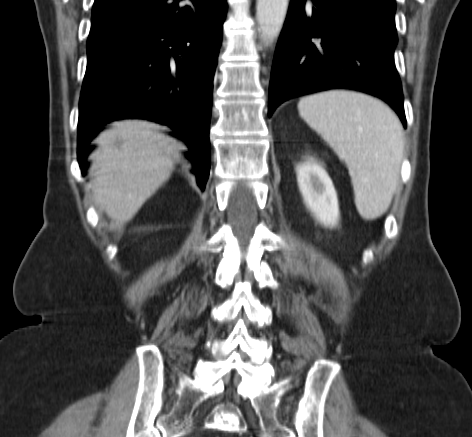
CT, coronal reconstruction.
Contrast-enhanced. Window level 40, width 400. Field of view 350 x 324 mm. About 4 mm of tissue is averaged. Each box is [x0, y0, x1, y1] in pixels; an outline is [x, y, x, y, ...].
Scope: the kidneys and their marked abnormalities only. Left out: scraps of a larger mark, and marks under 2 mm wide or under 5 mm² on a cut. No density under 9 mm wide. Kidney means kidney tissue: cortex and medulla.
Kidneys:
The right kidney is not seen on this cut. Left kidney [295, 155, 342, 229].
No focal abnormality is recorded in the left kidney on this cut.